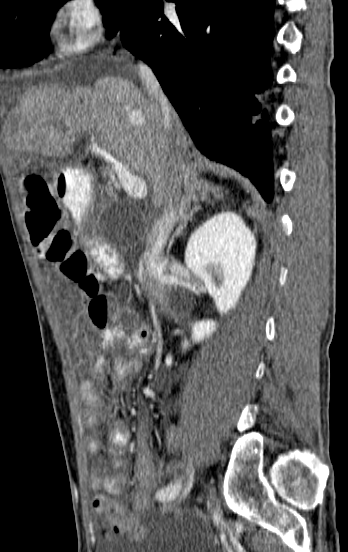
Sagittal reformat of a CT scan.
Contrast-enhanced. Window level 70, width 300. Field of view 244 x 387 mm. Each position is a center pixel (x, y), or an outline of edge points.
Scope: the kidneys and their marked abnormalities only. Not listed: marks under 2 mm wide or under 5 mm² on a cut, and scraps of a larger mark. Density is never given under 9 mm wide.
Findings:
Right kidney tissue: in two parts, outline (221, 212) (234, 212) (237, 214) (250, 232) (254, 235) (253, 267) (251, 269) (249, 280) (244, 286) (244, 288) (241, 290) (239, 297) (230, 308) (230, 310) (219, 310) (217, 308) (216, 303) (206, 293) (203, 281) (198, 280) (198, 278) (190, 271) (186, 259) (187, 244) (190, 241) (191, 236) (196, 232) (201, 225) (215, 216) (218, 216) and outline (200, 321) (212, 321) (213, 322) (213, 329) (208, 334) (204, 336) (202, 340) (196, 340) (193, 335) (193, 327) (195, 323) (198, 323).
No focal lesion is recorded in the right kidney on this cut.